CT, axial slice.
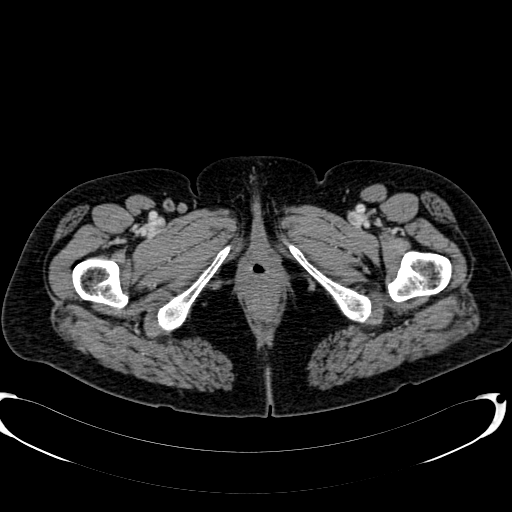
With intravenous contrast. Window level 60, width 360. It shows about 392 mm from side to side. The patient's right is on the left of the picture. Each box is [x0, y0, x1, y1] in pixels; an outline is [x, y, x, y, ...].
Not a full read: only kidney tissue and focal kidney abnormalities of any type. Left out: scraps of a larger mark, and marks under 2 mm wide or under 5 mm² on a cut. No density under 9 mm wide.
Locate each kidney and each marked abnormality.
The slice lies below the level of the kidneys, by about 22 cm; no kidney tissue is cut.